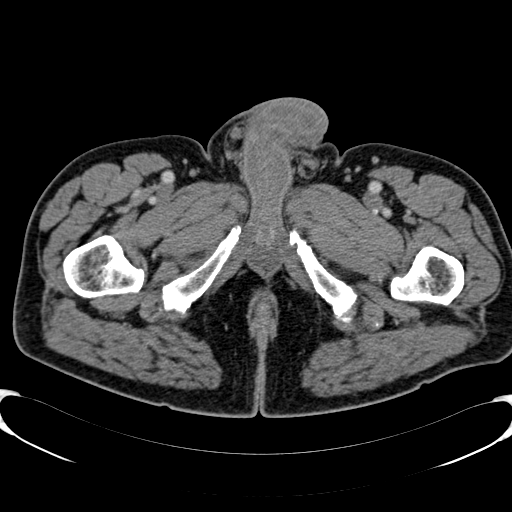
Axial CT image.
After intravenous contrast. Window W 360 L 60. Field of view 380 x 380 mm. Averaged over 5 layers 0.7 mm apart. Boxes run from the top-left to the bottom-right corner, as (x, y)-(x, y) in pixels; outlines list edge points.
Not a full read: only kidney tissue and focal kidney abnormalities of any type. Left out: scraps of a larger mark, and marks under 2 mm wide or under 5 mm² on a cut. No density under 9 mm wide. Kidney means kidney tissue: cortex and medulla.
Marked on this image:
No kidney is on this slice, which lies roughly 23 cm below the level of the kidneys.